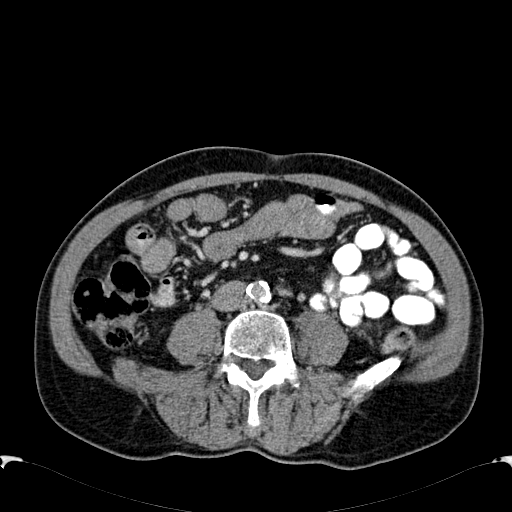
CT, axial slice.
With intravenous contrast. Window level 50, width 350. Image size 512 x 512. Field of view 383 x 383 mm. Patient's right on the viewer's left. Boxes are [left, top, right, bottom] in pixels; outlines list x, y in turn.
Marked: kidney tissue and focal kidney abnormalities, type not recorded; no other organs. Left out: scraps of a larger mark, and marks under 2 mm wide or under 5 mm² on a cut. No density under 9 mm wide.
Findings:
No kidney is on this slice, which lies less than 3 cm below the level of the kidneys.